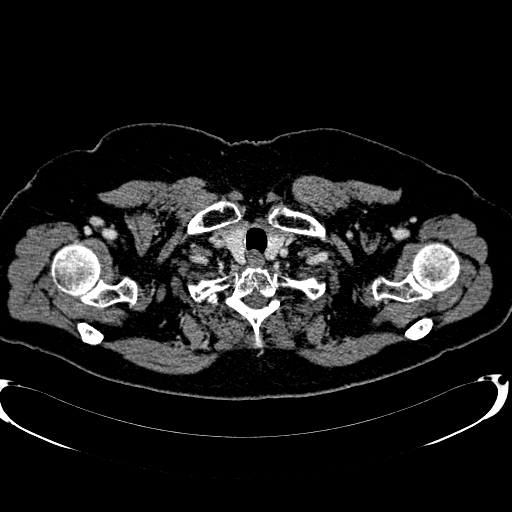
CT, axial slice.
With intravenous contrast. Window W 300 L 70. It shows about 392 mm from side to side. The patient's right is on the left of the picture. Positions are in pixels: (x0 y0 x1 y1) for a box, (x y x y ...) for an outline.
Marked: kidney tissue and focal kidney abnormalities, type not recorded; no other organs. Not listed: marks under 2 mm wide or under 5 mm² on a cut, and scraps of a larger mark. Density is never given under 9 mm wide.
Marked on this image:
No kidney is on this slice, which lies roughly 22 cm above the level of the kidneys.